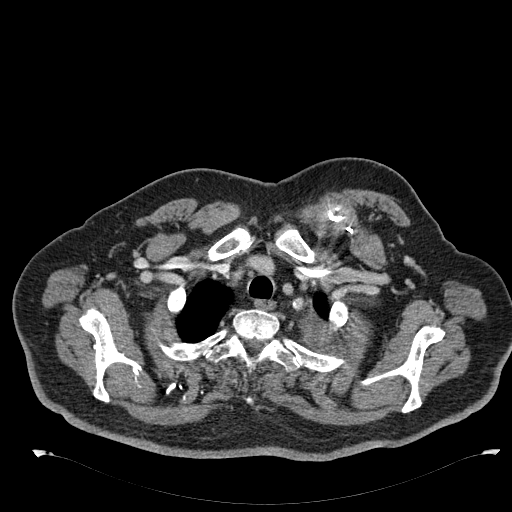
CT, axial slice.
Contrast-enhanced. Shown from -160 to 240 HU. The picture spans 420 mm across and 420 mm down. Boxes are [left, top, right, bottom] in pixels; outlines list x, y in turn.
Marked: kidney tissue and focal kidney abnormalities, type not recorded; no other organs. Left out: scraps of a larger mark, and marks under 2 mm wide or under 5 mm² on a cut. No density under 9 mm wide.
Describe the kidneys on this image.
The slice lies above the level of the kidneys, by about 24 cm; no kidney tissue is cut.